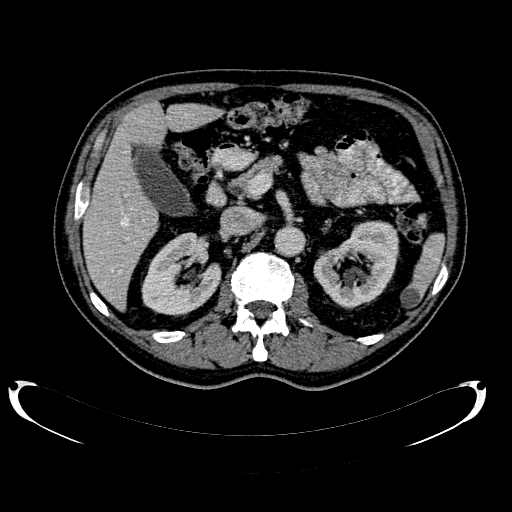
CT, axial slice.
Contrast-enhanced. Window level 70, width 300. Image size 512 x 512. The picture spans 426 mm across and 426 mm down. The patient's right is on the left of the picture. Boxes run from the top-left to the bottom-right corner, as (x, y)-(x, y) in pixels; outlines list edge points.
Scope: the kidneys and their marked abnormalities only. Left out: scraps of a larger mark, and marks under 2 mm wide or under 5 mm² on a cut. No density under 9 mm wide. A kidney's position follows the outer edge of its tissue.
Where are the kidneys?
Right kidney tissue: outline (186, 233) (196, 234) (197, 246) (192, 256) (183, 257) (179, 260) (180, 273) (179, 276) (177, 276) (174, 279) (172, 283) (173, 285) (176, 288) (184, 288) (187, 290) (195, 288) (198, 284) (203, 281) (204, 274) (211, 265) (218, 265) (222, 276) (214, 294) (201, 307) (187, 314) (164, 315) (146, 306) (142, 298) (142, 285) (150, 264) (159, 251) (169, 242); the slice crosses its middle third. Left kidney tissue: outline (370, 221) (387, 222) (393, 226) (398, 233) (398, 256) (396, 261) (395, 272) (390, 283) (383, 292) (373, 299) (357, 307) (339, 306) (331, 299) (331, 297) (327, 294) (323, 287) (315, 278) (314, 265) (318, 258) (318, 253) (322, 255) (326, 251) (333, 250) (340, 246) (351, 237) (352, 232) (356, 226).
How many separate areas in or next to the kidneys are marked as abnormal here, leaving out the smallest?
One.
Left renal lesion, at (318, 248)-(327, 256); seen only at its margin on this cut.
No lesion is recorded in the right kidney on this cut.